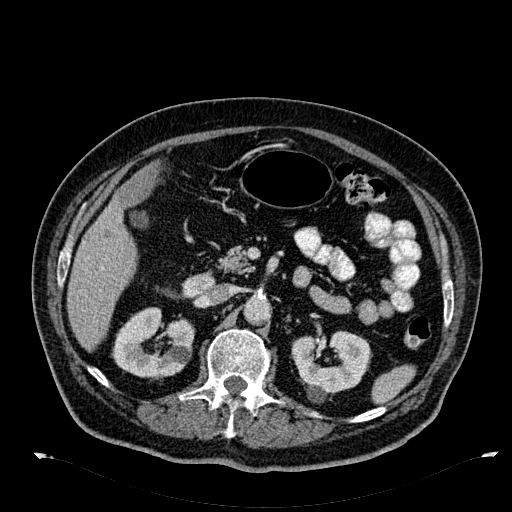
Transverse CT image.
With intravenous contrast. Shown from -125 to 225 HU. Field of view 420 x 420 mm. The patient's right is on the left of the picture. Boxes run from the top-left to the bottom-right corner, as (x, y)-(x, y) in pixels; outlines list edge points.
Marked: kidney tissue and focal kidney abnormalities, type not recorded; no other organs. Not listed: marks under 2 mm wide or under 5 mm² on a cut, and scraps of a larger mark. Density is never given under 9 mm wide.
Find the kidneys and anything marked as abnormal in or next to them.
Right kidney tissue: in two parts, outline (147, 309) (159, 310) (161, 314) (162, 328) (154, 336) (142, 344) (142, 348) (145, 352) (149, 354) (155, 353) (160, 356) (170, 354) (171, 357) (177, 362) (186, 363) (177, 374) (173, 376) (166, 378) (138, 377) (133, 373) (125, 371) (117, 363) (114, 356) (116, 337) (119, 331) (129, 320) and outline (178, 320) (187, 321) (193, 328) (194, 339) (191, 345) (191, 348) (185, 345) (175, 345) (175, 340) (173, 338) (169, 327) (173, 322); the slice crosses its mid portion. Left kidney tissue: outline (336, 332) (346, 332) (360, 336) (361, 338) (366, 340) (369, 345) (369, 349) (371, 350) (371, 357) (369, 358) (368, 366) (361, 382) (354, 388) (337, 391) (336, 393) (328, 393) (326, 390) (318, 385) (308, 387) (308, 385) (301, 378) (299, 370) (297, 369) (294, 360) (294, 341) (303, 338) (304, 336) (312, 336) (316, 339) (315, 350) (312, 352) (311, 354) (315, 362) (320, 367) (323, 368) (337, 367) (341, 365) (341, 361) (333, 348) (330, 346) (330, 338).
- Focal abnormality of the right kidney, medial part, 1.8 x 1.6 cm, at (169, 344)-(193, 364); average density 10 HU, close to water in density.
- Focal abnormality of the left kidney, posteromedial part, 1.9 x 1.5 cm, at (305, 384)-(329, 405); attenuation near 15 HU, near water density, hypodense to the adjacent parenchyma (130 HU).